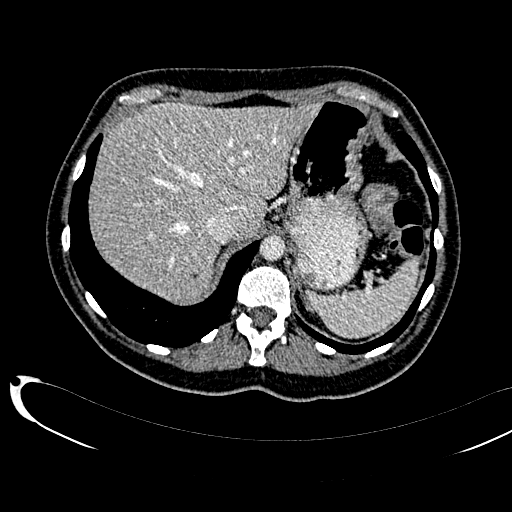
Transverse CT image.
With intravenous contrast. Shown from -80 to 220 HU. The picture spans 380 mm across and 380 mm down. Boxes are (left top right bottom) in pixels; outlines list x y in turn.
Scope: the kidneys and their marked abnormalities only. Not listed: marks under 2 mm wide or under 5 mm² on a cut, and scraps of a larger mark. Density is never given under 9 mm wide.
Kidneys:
The slice lies above the level of the kidneys, by less than 3 cm; no kidney tissue is cut.